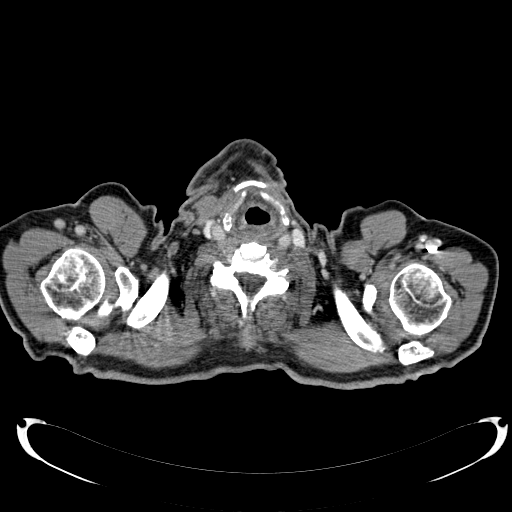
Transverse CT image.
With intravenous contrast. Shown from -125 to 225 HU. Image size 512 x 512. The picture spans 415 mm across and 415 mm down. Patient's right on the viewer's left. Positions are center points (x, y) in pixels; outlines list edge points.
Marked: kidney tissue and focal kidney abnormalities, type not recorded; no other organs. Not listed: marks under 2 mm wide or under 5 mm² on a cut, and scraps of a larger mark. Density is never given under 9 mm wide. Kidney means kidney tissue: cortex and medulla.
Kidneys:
No kidney is on this slice, which lies about 33 cm above the level of the kidneys.